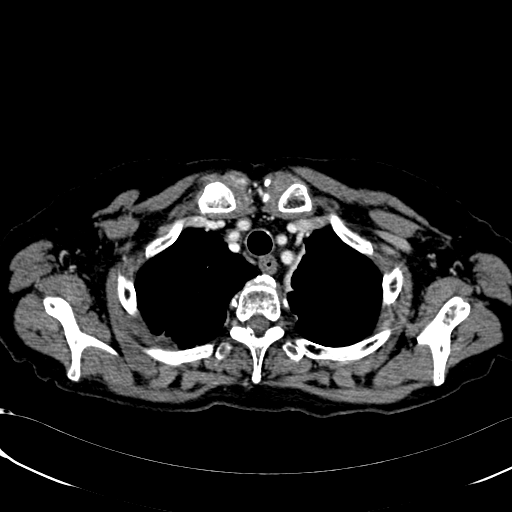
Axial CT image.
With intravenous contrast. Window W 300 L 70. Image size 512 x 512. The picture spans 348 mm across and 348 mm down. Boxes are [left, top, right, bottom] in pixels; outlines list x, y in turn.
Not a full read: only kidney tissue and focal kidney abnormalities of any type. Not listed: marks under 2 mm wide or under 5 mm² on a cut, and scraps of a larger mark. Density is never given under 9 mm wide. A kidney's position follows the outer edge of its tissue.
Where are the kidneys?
The slice lies above the level of the kidneys, by about 24 cm; no kidney tissue is cut.
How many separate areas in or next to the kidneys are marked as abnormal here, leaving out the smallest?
None.